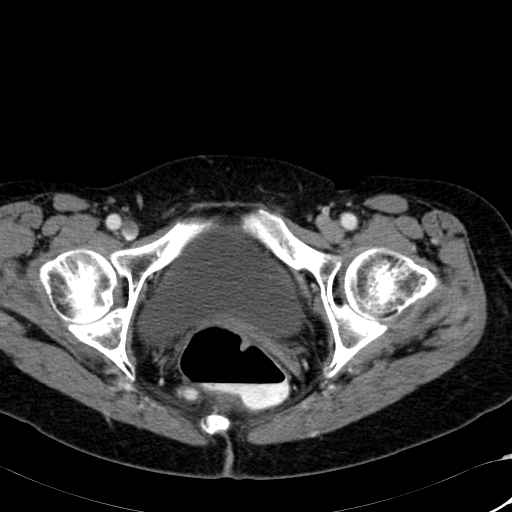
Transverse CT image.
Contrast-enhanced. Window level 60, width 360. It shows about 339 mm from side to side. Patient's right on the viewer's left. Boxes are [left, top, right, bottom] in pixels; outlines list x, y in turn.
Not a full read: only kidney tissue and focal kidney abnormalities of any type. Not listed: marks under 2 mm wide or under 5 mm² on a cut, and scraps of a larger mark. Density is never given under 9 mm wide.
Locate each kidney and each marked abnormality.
No kidney is on this slice, which lies about 17 cm below the level of the kidney.